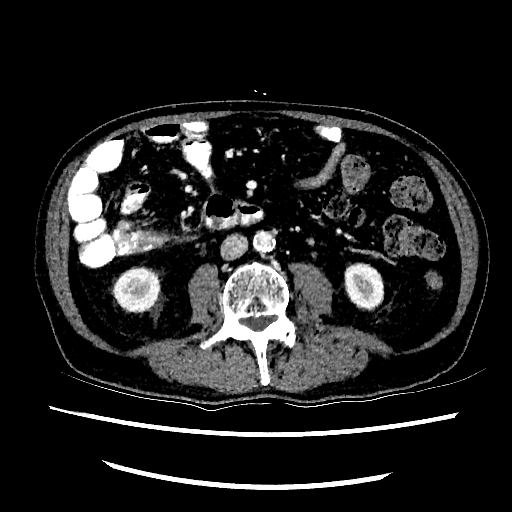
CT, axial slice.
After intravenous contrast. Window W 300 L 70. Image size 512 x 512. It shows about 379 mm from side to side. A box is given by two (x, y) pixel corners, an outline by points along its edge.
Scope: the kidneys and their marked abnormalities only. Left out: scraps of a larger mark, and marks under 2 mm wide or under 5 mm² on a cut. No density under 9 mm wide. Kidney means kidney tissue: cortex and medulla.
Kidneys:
Right kidney tissue: (113, 265)-(161, 314), at the level of its lower pole. Left kidney tissue: (342, 261)-(386, 311), cut through its lower pole.
No abnormality is recorded in either kidney on this cut.